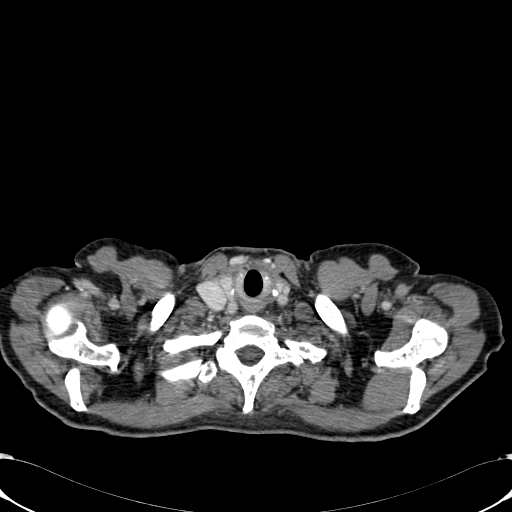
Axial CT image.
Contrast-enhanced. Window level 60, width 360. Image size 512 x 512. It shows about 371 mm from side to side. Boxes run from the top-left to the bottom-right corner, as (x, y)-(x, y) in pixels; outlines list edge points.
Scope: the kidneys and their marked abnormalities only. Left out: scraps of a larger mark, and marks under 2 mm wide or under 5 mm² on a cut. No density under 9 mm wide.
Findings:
This slice is roughly 29 cm above the level of the kidneys and shows no kidney.